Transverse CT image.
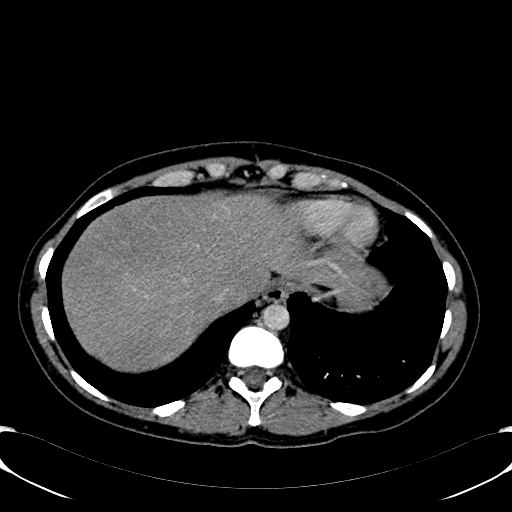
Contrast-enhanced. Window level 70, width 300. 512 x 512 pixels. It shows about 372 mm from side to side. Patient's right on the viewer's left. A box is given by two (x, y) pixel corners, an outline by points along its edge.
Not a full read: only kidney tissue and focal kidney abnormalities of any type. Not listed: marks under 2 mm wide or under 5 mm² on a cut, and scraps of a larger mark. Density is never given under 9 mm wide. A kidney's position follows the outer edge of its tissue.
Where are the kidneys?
This slice is less than 3 cm above the level of the kidneys and shows no kidney.
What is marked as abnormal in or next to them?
None.